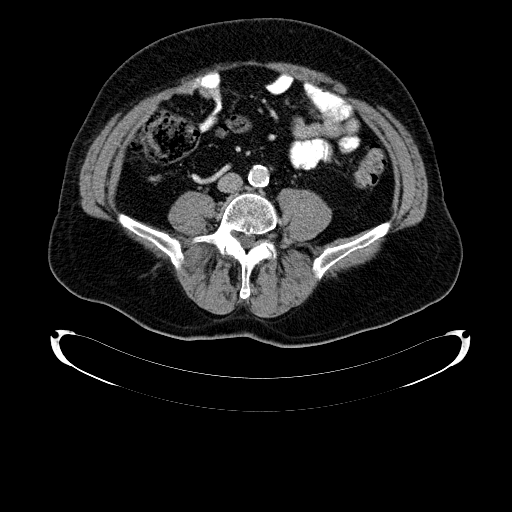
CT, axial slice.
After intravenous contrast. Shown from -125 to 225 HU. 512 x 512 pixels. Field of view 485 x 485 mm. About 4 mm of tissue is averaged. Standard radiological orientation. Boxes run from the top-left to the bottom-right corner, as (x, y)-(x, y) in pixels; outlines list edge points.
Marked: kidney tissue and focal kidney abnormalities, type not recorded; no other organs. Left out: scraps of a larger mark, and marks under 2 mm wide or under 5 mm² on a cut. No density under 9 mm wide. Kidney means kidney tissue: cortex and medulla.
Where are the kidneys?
This slice is less than 3 cm below the level of the kidneys and shows no kidney.
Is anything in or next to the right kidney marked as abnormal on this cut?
No.
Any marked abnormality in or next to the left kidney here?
No.